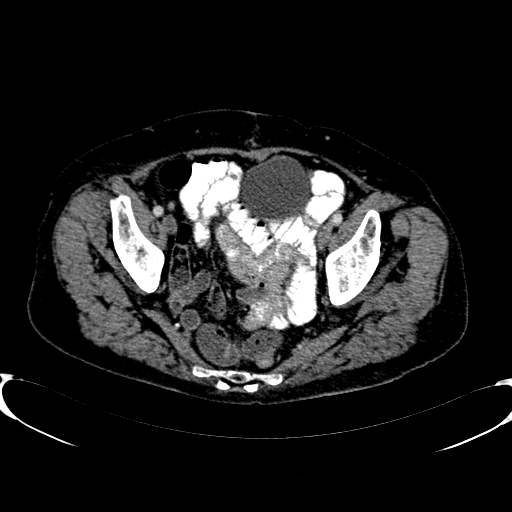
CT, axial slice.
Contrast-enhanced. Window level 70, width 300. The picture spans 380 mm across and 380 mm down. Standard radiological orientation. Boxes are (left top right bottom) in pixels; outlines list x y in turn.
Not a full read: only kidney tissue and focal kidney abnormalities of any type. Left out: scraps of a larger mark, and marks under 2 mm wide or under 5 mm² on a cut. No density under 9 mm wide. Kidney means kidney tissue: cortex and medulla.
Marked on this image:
The slice lies below the level of the kidney, by roughly 9 cm; no kidney tissue is cut.